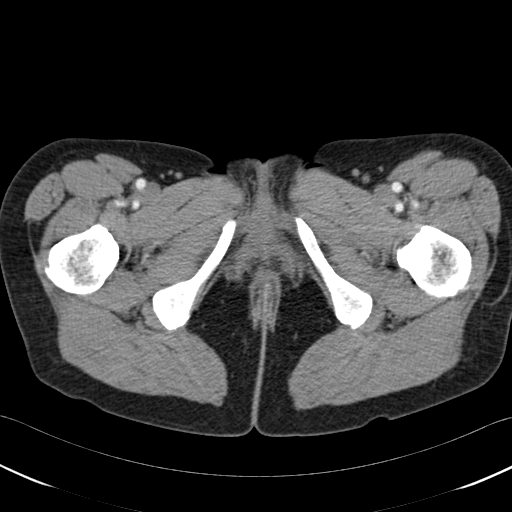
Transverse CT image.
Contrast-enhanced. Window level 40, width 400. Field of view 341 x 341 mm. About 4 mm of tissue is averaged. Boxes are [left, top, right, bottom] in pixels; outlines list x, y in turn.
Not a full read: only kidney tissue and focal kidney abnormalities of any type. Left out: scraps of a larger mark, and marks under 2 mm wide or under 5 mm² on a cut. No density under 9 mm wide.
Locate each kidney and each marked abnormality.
This slice is about 23 cm below the level of the kidneys and shows no kidney.